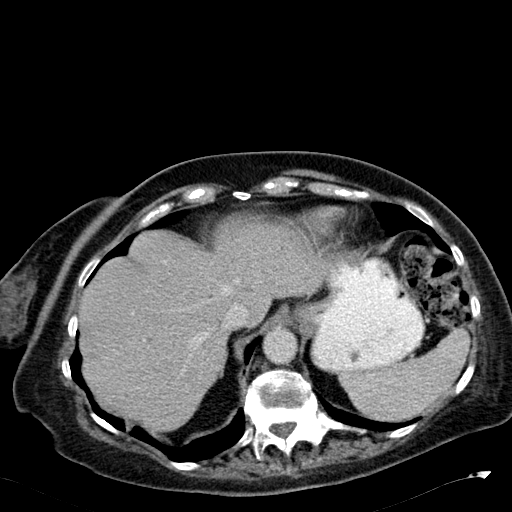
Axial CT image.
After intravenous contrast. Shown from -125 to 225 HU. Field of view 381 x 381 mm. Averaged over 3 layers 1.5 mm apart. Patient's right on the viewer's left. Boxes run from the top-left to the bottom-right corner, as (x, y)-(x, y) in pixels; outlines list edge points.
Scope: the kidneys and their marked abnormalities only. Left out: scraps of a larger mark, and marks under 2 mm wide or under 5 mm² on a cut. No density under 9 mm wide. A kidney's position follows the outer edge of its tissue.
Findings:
No kidney is on this slice, which lies less than 3 cm above the level of the kidneys.